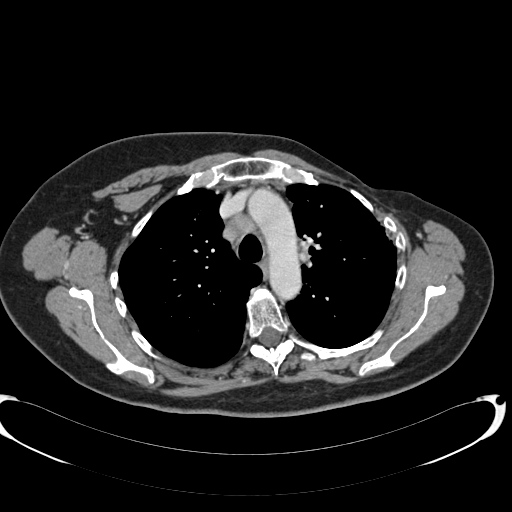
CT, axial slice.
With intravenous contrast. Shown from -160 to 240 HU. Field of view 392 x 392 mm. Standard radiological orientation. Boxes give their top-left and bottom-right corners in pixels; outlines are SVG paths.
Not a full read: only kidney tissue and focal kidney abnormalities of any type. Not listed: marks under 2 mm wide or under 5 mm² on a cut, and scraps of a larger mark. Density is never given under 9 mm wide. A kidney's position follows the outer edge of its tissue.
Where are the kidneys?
This slice is roughly 19 cm above the level of the kidneys and shows no kidney.
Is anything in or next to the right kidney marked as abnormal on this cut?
No.
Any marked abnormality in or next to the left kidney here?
No.